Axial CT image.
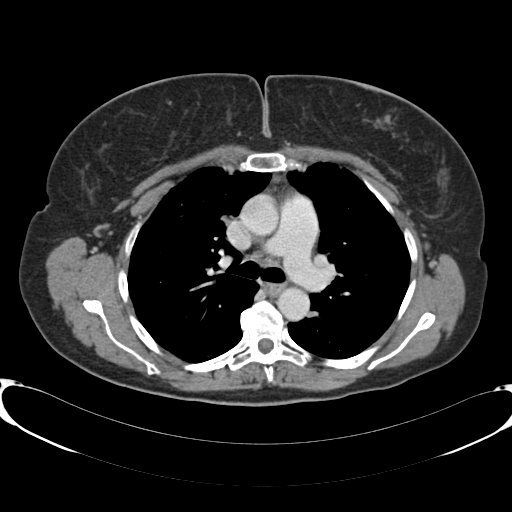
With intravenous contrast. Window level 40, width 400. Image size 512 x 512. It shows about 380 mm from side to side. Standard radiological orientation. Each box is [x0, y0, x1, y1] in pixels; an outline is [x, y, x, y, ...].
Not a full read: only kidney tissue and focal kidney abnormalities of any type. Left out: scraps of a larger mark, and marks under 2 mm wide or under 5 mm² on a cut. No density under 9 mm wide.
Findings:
The slice lies above the level of the kidneys, by about 13 cm; no kidney tissue is cut.